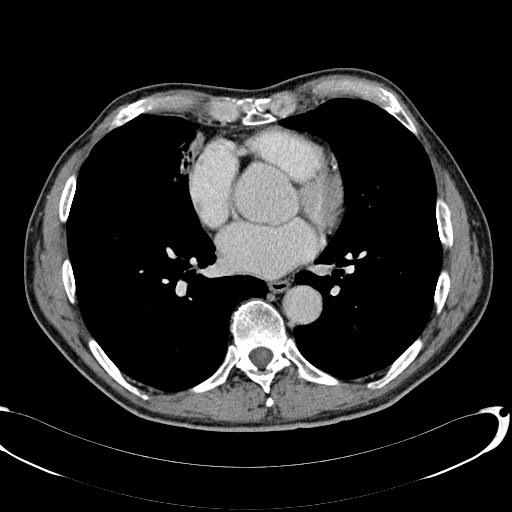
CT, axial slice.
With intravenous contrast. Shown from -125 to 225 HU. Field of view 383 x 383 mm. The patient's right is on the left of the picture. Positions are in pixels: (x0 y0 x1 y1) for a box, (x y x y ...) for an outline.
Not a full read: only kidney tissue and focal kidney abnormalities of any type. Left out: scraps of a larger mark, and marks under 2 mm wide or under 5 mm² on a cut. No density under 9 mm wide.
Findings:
The slice lies above the level of the kidneys, by about 12 cm; no kidney tissue is cut.